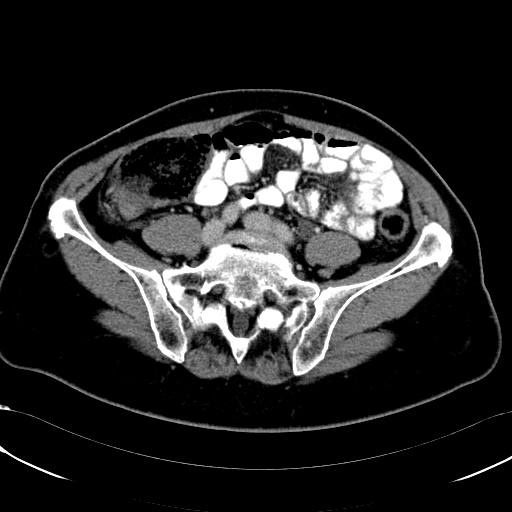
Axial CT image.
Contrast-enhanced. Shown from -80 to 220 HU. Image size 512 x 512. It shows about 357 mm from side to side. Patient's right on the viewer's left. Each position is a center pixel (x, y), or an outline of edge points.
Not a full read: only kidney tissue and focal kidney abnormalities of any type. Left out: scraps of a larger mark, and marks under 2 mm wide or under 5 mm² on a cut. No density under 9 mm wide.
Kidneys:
No kidney is on this slice, which lies less than 3 cm below the level of the kidneys.